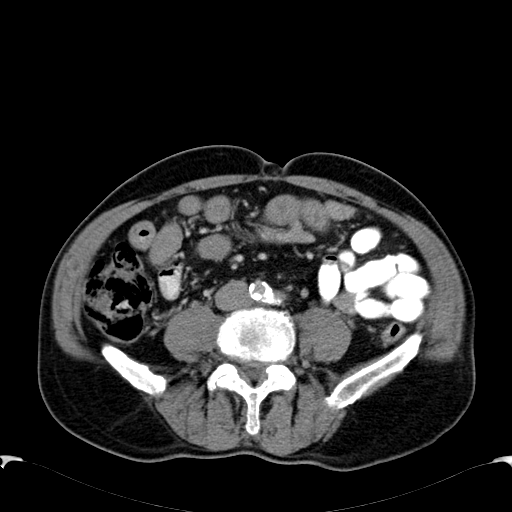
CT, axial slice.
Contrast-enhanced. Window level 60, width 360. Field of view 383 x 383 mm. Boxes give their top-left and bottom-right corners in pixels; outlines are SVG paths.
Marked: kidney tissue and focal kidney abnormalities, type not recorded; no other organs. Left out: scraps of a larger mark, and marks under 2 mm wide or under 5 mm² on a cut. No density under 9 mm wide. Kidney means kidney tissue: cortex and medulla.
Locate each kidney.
No kidney is on this slice, which lies roughly 3 cm below the level of the kidneys.
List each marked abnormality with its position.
None.